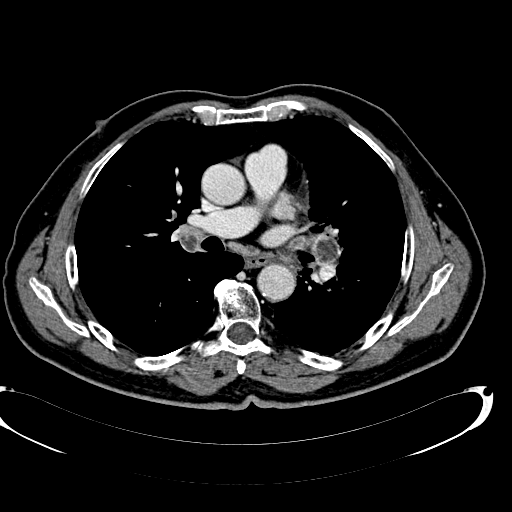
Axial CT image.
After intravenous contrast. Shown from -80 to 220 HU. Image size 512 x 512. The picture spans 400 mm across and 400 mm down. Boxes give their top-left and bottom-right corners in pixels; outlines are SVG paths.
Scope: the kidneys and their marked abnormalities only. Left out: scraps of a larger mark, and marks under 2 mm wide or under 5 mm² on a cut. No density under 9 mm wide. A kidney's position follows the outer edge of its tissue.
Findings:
The slice lies above the level of the kidney, by about 16 cm; no kidney tissue is cut.